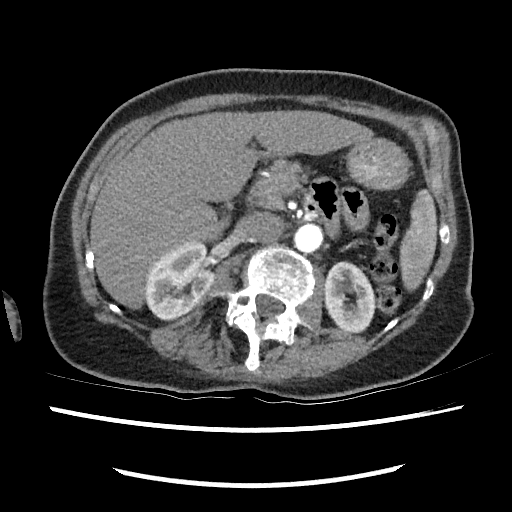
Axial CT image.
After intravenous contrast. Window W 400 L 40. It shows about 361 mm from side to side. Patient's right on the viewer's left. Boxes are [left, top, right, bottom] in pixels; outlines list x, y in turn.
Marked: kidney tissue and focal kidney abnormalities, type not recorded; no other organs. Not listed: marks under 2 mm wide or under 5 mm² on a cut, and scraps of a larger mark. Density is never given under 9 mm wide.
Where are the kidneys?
The right renal parenchyma is at [145, 242, 215, 322]. The left renal parenchyma is at [323, 260, 377, 335], cut through its lower pole.
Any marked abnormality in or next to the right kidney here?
No. No focal abnormality is recorded in the right kidney on this cut.
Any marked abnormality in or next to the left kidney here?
No. No focal abnormality is marked in the left kidney on this image.